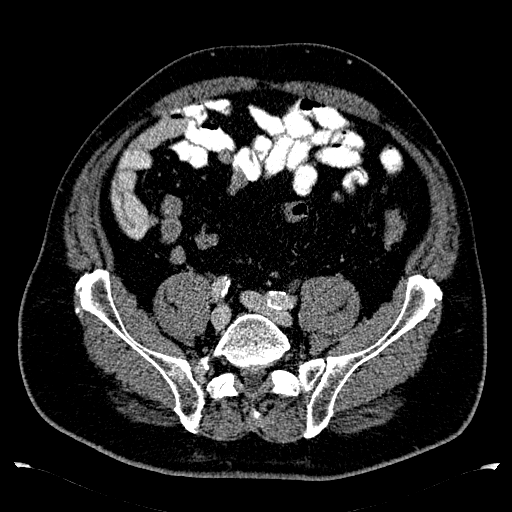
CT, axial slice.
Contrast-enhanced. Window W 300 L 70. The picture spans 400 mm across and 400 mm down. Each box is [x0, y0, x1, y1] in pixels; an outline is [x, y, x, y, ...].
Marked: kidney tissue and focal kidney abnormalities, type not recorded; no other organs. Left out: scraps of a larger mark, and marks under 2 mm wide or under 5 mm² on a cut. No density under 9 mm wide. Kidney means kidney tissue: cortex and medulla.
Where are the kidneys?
This slice is about 7 cm below the level of the kidneys and shows no kidney.
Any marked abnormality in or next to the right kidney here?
No.
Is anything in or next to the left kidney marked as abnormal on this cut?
No.